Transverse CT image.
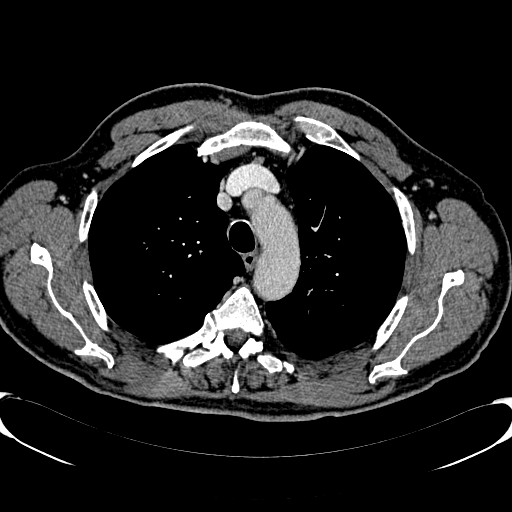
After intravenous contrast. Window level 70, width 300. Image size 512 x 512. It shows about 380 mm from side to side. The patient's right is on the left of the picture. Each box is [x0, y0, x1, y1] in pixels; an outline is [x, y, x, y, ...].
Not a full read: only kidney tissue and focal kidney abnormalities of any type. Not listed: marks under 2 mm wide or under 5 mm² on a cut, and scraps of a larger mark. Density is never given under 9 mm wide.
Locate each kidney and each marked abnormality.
This slice is about 21 cm above the level of the kidneys and shows no kidney.